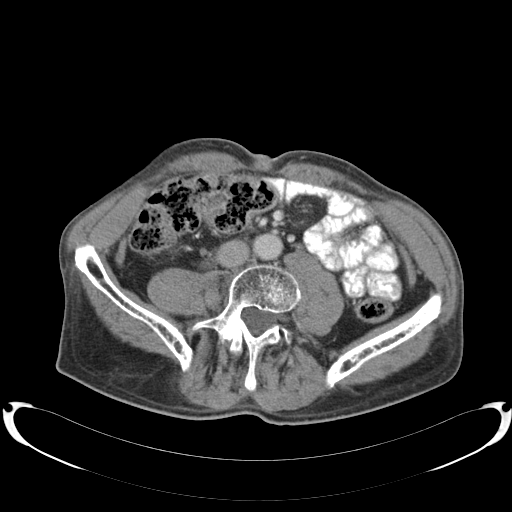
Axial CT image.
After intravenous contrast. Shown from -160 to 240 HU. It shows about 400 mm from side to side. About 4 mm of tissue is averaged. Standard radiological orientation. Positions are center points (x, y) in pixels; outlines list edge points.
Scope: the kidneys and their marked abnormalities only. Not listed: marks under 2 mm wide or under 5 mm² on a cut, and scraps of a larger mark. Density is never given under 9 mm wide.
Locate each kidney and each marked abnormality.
The slice lies below the level of the kidneys, by less than 3 cm; no kidney tissue is cut.